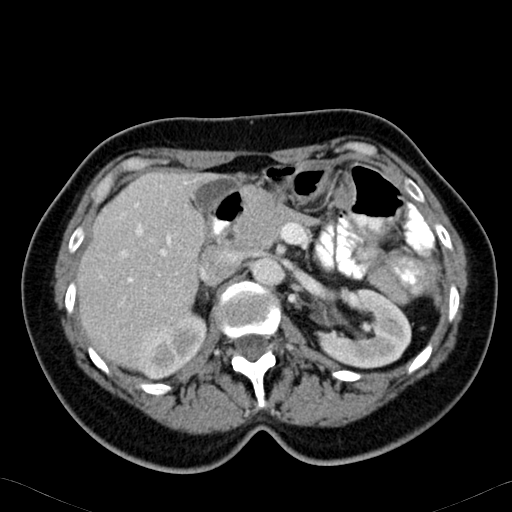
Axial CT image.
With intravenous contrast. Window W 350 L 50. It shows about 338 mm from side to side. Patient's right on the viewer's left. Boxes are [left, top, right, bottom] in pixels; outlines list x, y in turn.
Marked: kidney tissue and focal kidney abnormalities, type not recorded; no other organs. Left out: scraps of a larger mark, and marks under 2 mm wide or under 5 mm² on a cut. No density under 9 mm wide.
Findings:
Right kidney [139, 312, 208, 381], at the level of its upper third. The left renal parenchyma is at [318, 288, 413, 370]; the slice crosses its middle third.
No focal abnormality is marked in either kidney on this image.